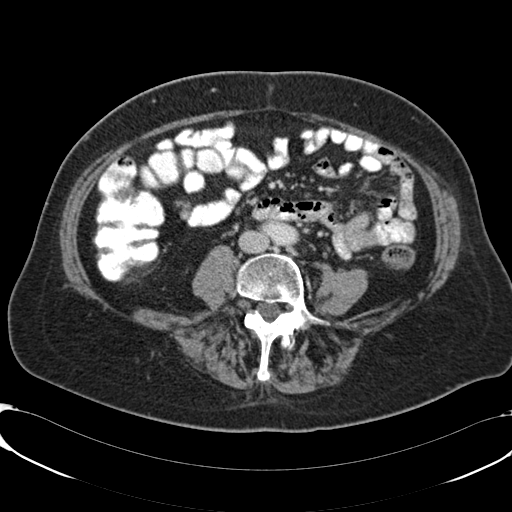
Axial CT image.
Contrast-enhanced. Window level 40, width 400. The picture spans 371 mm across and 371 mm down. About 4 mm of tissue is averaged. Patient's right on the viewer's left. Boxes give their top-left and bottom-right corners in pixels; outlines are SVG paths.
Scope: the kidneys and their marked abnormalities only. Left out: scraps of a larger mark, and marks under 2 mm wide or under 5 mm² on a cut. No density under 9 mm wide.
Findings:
This slice is less than 3 cm below the level of the kidneys and shows no kidney.